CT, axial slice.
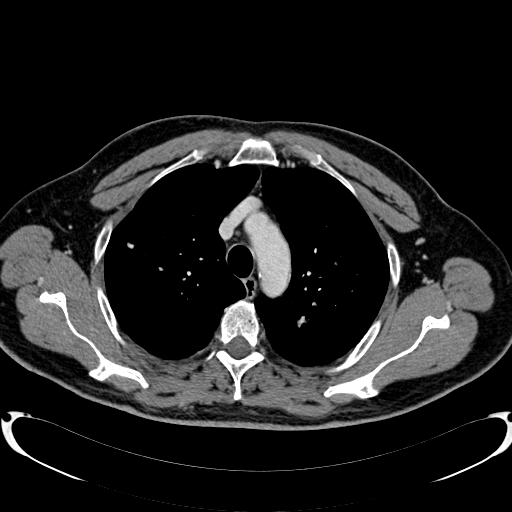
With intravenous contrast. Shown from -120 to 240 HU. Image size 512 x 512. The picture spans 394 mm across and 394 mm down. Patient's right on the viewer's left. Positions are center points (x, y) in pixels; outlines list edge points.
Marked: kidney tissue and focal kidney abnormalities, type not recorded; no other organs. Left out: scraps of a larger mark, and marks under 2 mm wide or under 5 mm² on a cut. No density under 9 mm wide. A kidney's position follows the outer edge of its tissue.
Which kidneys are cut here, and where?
The slice lies above the level of the kidneys, by roughly 20 cm; no kidney tissue is cut.
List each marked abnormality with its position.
None.